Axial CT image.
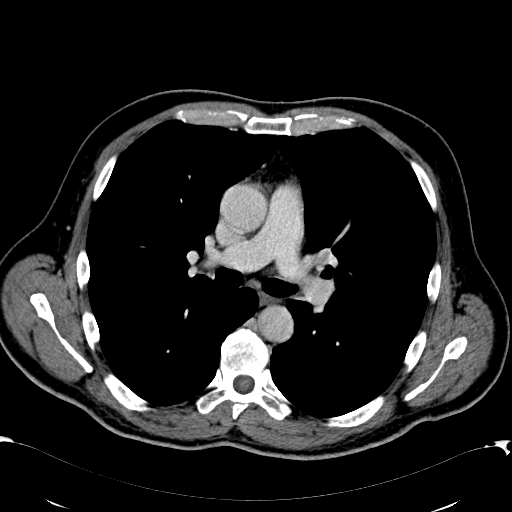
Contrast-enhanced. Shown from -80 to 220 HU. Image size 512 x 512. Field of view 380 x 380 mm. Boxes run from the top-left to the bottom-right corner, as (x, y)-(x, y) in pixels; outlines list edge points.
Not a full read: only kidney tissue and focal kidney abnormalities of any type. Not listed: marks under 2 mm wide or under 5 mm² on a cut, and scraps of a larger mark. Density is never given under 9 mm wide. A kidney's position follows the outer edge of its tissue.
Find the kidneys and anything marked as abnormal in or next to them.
The slice lies above the level of the kidneys, by roughly 13 cm; no kidney tissue is cut.